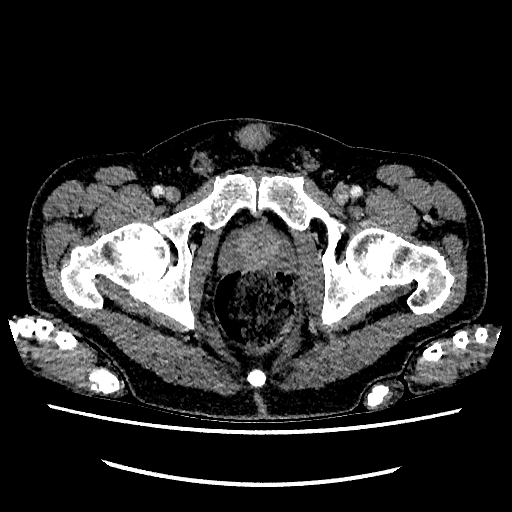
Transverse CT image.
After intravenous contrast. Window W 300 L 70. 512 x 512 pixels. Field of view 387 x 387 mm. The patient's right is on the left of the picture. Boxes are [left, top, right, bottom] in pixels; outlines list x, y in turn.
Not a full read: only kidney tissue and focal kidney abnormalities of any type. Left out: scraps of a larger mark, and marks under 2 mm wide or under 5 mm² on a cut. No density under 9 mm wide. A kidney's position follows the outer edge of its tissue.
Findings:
No kidney is on this slice, which lies about 20 cm below the level of the kidney.